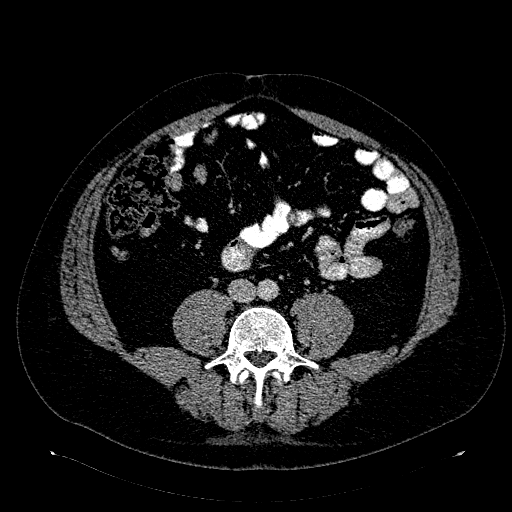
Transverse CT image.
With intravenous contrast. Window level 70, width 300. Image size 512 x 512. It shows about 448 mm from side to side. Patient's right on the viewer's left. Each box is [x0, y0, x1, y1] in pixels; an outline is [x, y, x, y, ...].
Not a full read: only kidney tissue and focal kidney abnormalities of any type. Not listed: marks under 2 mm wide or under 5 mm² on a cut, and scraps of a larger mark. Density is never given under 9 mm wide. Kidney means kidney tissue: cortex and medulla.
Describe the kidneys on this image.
The slice lies below the level of the kidneys, by about 3 cm; no kidney tissue is cut.